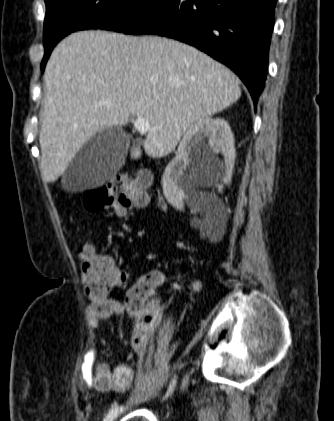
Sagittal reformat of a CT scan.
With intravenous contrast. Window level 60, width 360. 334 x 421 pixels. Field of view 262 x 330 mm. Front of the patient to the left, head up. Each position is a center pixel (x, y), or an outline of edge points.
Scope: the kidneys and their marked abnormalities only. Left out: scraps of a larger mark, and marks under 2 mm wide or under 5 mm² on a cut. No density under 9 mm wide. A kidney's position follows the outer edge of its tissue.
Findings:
Right kidney tissue: outline (205, 117) (222, 117) (230, 125) (235, 146) (234, 170) (232, 172) (231, 178) (227, 180) (225, 164) (217, 148) (207, 140) (202, 140) (193, 150) (191, 157) (182, 173) (181, 181) (185, 196) (184, 203) (182, 207) (179, 209) (171, 205) (164, 195) (163, 175) (168, 165) (174, 158) (181, 138) (186, 130).
No abnormality is recorded in the right kidney on this cut.